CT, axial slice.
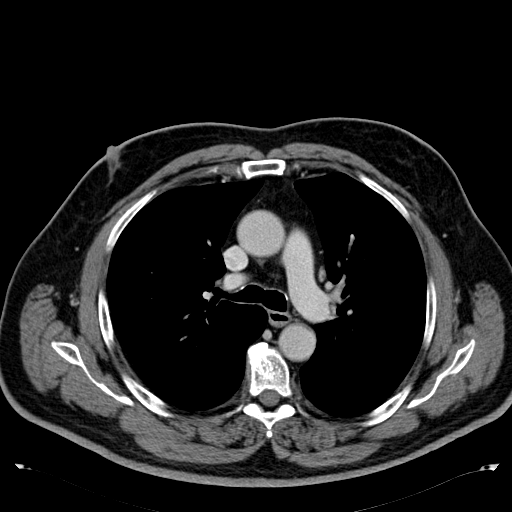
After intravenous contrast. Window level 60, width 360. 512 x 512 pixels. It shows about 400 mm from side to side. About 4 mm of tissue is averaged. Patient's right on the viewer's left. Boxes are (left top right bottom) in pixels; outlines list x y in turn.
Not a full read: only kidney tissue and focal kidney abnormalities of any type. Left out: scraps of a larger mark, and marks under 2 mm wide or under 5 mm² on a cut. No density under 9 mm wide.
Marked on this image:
This slice is roughly 17 cm above the level of the kidneys and shows no kidney.